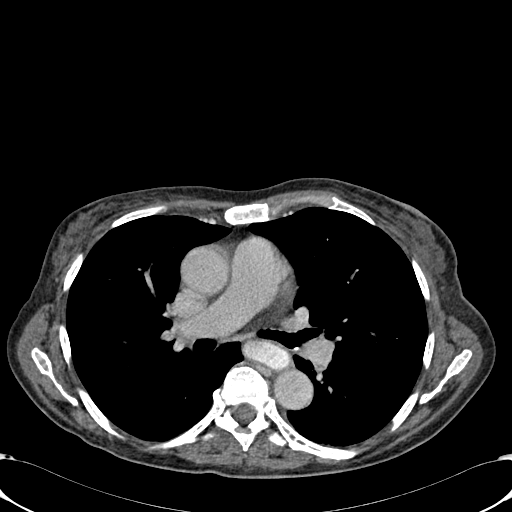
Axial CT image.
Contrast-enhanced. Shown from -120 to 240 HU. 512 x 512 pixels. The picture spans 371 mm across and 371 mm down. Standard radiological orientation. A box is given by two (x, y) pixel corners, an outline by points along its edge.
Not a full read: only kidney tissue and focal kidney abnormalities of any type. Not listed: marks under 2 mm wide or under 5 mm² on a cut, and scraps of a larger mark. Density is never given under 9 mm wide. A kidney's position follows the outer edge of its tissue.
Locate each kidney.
The slice lies above the level of the kidneys, by about 18 cm; no kidney tissue is cut.
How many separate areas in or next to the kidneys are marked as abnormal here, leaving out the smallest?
None.